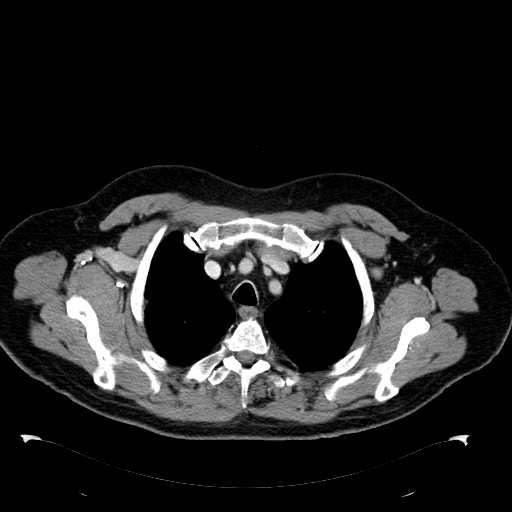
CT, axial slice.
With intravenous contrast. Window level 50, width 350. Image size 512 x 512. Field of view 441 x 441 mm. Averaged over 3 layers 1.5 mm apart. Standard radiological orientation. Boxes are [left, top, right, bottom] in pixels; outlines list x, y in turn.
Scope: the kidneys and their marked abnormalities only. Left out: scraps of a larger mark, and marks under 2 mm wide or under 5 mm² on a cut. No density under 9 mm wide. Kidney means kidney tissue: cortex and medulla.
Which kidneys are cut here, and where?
No kidney is on this slice, which lies about 20 cm above the level of the kidneys.
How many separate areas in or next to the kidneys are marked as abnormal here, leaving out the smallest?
None.